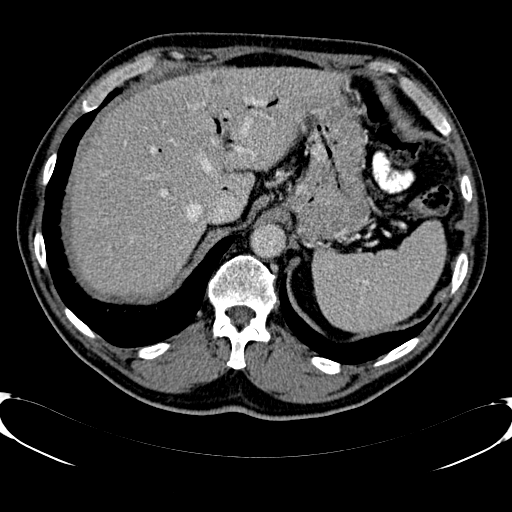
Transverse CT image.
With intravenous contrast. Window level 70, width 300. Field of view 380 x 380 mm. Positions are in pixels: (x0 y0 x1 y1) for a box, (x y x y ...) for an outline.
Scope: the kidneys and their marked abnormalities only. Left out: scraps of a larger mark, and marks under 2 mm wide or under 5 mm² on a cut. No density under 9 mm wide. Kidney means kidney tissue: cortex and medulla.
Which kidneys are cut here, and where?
No kidney is on this slice, which lies less than 3 cm above the level of the kidneys.
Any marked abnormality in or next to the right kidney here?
No.
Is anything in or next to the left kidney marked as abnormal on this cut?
No.